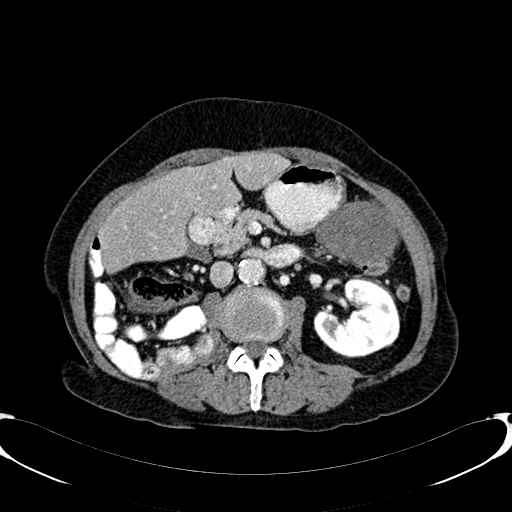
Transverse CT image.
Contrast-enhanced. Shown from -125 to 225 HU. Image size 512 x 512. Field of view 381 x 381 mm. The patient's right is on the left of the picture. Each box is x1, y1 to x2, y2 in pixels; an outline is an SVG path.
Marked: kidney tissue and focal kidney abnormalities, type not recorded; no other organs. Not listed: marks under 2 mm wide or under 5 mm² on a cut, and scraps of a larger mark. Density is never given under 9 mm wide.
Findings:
The right renal fossa holds no kidney. Left kidney x1=312 y1=278 x2=402 y2=358, cut through its middle third.
The left kidney shows no marked lesion here.